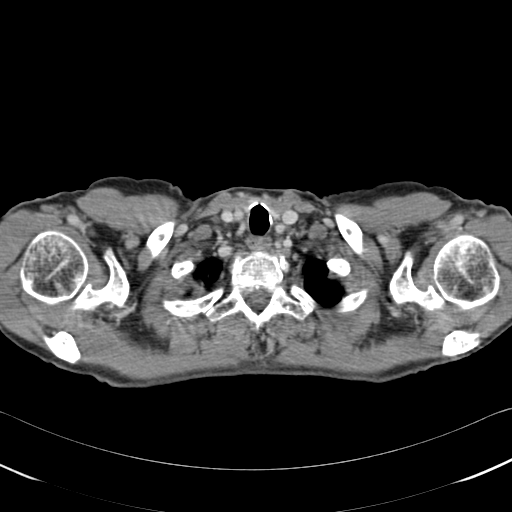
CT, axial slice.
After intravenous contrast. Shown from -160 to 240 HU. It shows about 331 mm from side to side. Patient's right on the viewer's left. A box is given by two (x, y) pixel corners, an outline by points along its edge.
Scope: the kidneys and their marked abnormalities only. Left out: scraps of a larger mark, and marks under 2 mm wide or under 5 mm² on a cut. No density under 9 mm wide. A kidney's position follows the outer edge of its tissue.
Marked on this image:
No kidney is on this slice, which lies roughly 24 cm above the level of the kidneys.